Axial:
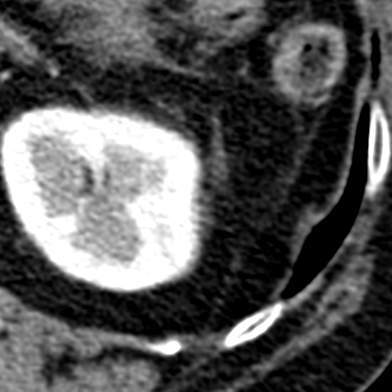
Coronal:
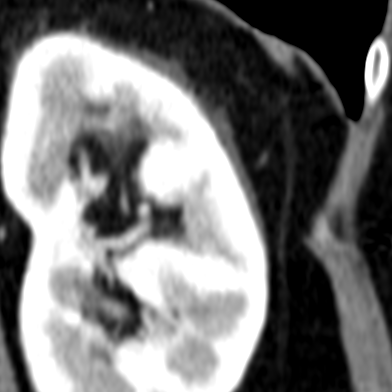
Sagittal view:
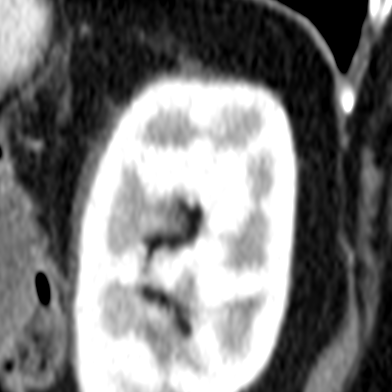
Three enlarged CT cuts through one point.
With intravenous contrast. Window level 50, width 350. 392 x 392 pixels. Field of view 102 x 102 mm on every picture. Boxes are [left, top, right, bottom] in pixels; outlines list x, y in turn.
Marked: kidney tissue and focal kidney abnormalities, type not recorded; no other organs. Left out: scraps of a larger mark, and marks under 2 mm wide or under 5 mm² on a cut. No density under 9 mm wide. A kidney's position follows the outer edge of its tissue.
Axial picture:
Left kidney tissue: [0, 106, 205, 293]; the slice crosses its upper pole.
No focal abnormality is recorded in the left kidney on this cut.
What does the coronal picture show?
Left kidney [0, 28, 272, 391] (partly outside the picture).
No focal abnormality is marked in the left kidney on this image.
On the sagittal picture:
Left kidney tissue: [71, 73, 300, 391] (partly outside the picture).
No focal abnormality is marked in the left kidney on this image.